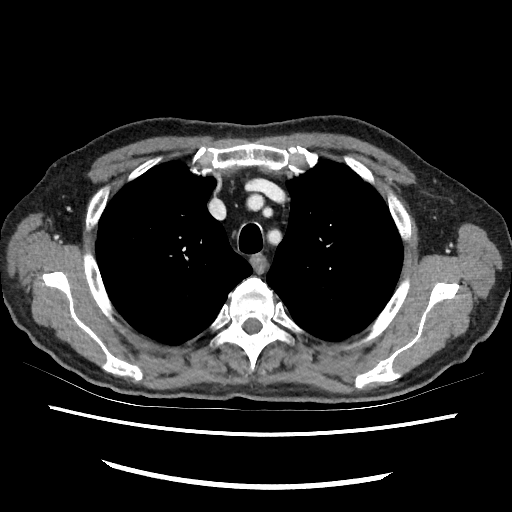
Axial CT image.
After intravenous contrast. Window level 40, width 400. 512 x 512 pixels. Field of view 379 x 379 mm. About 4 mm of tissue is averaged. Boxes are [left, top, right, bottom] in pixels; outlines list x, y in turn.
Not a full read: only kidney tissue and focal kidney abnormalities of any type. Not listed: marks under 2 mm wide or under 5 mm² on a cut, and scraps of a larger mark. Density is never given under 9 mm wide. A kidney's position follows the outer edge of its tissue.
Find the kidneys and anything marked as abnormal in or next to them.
No kidney is on this slice, which lies roughly 23 cm above the level of the kidneys.